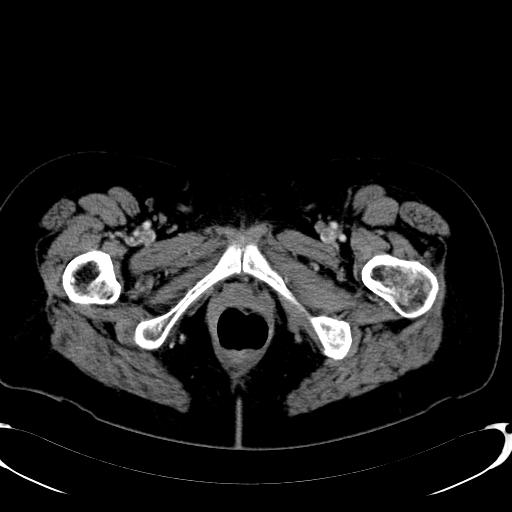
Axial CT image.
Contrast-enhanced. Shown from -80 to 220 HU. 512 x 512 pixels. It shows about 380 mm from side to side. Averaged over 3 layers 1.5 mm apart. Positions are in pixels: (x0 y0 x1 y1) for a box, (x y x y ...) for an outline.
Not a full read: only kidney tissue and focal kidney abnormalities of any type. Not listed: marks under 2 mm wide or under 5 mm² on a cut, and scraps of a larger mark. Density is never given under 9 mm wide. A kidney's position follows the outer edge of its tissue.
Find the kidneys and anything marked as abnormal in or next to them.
The slice lies below the level of the kidneys, by roughly 20 cm; no kidney tissue is cut.